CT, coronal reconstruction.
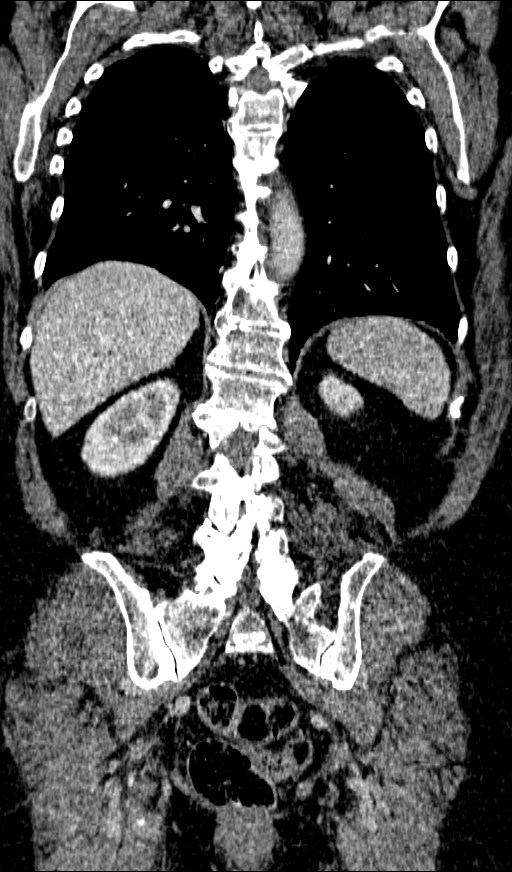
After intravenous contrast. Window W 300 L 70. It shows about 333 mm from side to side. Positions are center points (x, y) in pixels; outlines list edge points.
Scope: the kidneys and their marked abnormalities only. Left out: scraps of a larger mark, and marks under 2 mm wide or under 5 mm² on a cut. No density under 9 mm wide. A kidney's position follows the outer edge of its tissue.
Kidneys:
Right kidney tissue: outline (152, 381) (171, 381) (178, 391) (177, 405) (171, 421) (166, 428) (166, 431) (163, 433) (151, 454) (137, 468) (133, 468) (125, 473) (116, 473) (114, 475) (102, 475) (100, 473) (95, 473) (83, 458) (83, 448) (85, 446) (86, 437) (92, 423) (100, 416) (101, 413) (103, 413) (111, 404) (123, 395) (127, 394) (131, 390) (136, 390) (141, 385) (145, 385) (146, 383) (150, 383). Left kidney tissue: outline (327, 376) (334, 376) (345, 385) (351, 385) (357, 390) (360, 395) (361, 407) (351, 413) (338, 413) (333, 408) (331, 408) (321, 394) (320, 390) (321, 381).
No abnormality is recorded in either kidney on this cut.